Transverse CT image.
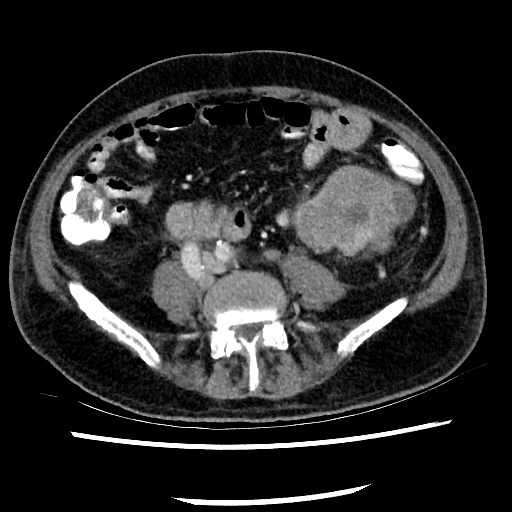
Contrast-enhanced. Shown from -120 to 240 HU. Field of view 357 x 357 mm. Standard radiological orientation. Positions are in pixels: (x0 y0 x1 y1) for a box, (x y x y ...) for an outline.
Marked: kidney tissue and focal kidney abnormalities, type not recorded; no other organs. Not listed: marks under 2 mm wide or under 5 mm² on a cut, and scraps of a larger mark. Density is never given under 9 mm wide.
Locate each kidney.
The right kidney is not seen on this cut. On the left, this cut meets only the focal abnormality; it joins the kidney tissue on other slices.
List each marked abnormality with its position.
- Focal abnormality of the left kidney, 8.9 x 6.6 cm, outline (345 165 352 165 357 168 371 171 390 178 395 182 406 186 414 192 417 197 417 207 415 213 408 222 404 222 394 227 393 241 389 246 388 251 386 252 377 250 369 243 367 244 358 253 350 256 341 254 338 251 336 245 324 252 314 252 308 247 303 240 296 235 294 231 294 213 297 207 307 202 331 175); about 70 HU inside.